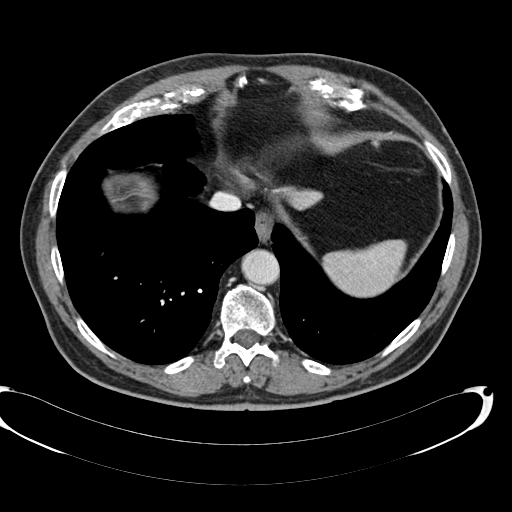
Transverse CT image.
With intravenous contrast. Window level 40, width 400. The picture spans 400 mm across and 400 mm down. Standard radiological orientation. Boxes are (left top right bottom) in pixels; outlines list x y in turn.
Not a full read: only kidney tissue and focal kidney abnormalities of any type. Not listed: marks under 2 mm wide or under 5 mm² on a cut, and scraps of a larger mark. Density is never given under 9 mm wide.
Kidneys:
This slice is roughly 7 cm above the level of the kidney and shows no kidney.